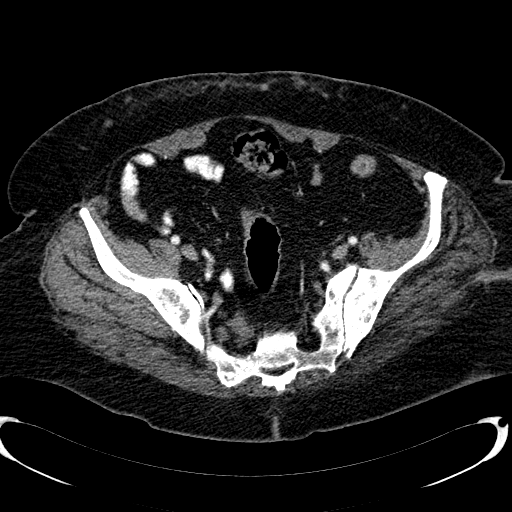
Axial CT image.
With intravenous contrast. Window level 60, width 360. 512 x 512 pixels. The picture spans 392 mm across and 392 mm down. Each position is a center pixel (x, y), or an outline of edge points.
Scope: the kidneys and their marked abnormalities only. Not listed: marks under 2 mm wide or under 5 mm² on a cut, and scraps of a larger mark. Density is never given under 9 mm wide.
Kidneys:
The slice lies below the level of the kidneys, by roughly 12 cm; no kidney tissue is cut.